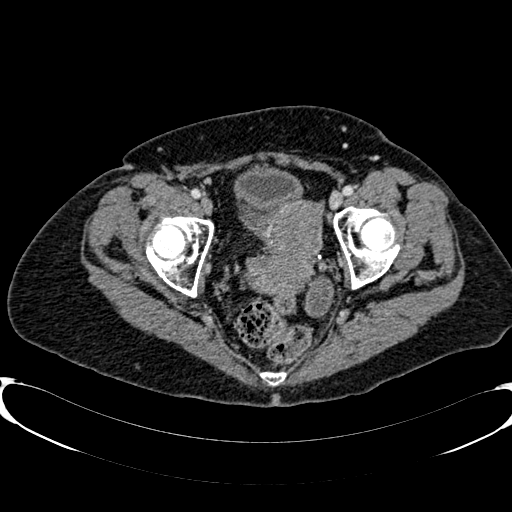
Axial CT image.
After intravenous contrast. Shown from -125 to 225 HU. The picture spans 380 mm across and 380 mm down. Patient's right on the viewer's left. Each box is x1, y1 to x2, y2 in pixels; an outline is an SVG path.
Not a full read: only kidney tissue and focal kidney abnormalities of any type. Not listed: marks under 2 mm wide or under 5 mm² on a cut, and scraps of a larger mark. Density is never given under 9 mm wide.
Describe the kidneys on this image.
No kidney is on this slice, which lies about 14 cm below the level of the kidneys.